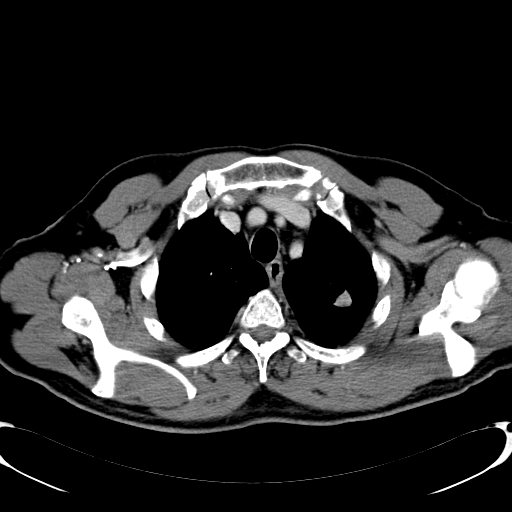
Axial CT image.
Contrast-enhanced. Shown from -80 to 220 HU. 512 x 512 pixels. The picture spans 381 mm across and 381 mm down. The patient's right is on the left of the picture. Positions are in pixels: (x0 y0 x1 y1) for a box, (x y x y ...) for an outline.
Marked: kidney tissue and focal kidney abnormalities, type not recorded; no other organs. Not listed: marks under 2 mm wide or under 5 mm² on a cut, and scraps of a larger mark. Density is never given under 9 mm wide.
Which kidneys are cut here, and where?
The slice lies above the level of the kidneys, by about 24 cm; no kidney tissue is cut.
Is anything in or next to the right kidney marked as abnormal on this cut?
No.
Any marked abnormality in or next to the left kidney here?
No.